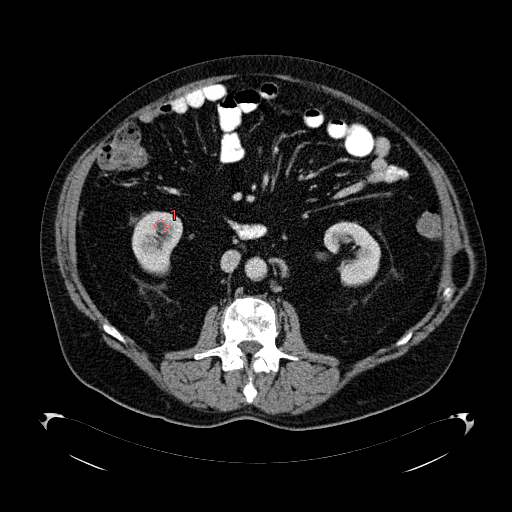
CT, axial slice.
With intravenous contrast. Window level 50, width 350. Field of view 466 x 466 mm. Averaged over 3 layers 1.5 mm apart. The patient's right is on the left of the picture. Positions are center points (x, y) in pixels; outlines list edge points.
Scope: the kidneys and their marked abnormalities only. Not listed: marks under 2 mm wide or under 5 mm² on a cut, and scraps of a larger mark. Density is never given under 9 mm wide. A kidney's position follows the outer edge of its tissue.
Right kidney tissue: outline (154, 212) (175, 214) (183, 223) (182, 236) (171, 252) (169, 260) (169, 270) (164, 274) (157, 274) (144, 269) (138, 261) (132, 246) (132, 237) (137, 225) (143, 218). Left kidney tissue: outline (341, 222) (352, 222) (362, 226) (373, 237) (380, 249) (380, 262) (377, 273) (371, 280) (364, 284) (343, 285) (341, 282) (343, 265) (346, 262) (355, 260) (359, 256) (360, 248) (353, 242) (343, 241) (340, 244) (339, 252) (332, 253) (324, 244) (324, 236) (326, 231) (333, 225).
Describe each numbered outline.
1. Focal lesion of the right kidney, anterior part, 10 by 8 mm.